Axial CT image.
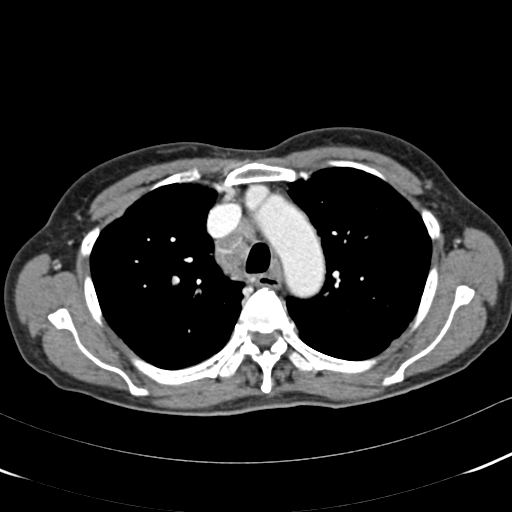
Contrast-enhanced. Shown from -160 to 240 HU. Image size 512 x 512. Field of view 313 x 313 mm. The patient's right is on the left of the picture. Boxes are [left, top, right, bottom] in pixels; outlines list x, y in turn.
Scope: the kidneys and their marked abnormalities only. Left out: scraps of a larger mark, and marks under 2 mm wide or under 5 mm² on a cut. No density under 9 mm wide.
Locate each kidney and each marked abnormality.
The slice lies above the level of the kidneys, by about 16 cm; no kidney tissue is cut.